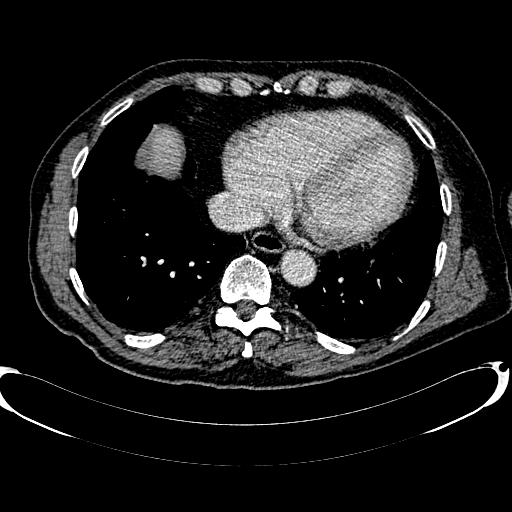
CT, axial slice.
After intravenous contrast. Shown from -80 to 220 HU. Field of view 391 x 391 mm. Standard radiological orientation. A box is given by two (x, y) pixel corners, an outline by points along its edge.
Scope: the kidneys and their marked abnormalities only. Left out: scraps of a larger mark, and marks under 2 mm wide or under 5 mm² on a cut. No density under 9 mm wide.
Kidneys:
The slice lies above the level of the kidneys, by about 7 cm; no kidney tissue is cut.